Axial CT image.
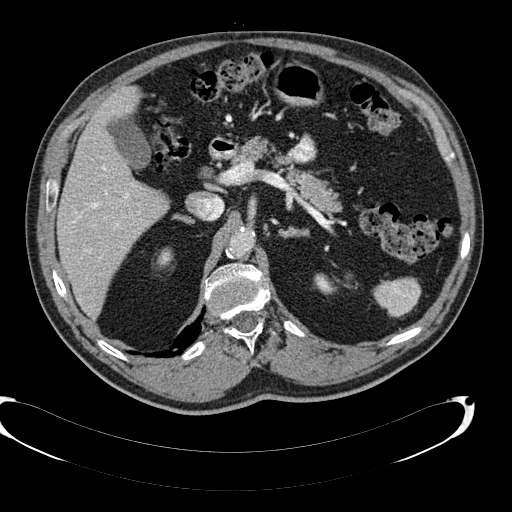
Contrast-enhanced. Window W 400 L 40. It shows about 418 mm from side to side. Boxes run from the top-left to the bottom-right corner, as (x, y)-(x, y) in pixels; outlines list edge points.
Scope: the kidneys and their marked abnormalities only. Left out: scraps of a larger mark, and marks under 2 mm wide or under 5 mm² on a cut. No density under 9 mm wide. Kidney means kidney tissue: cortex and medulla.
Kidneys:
The right renal parenchyma is at (152, 247)-(176, 271), at the level of its upper third. Left kidney (313, 271)-(338, 296); the slice crosses its upper third.
No focal abnormality is marked in either kidney on this image.